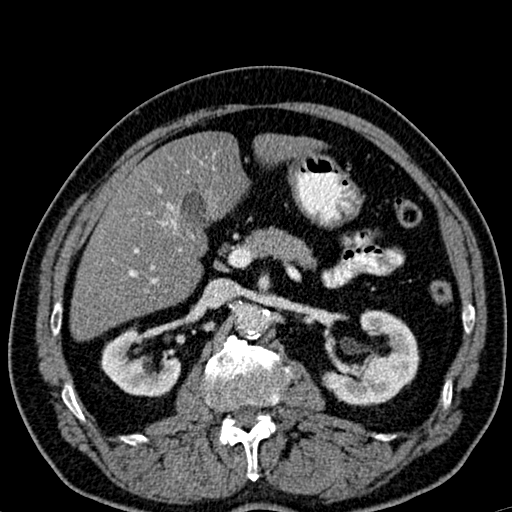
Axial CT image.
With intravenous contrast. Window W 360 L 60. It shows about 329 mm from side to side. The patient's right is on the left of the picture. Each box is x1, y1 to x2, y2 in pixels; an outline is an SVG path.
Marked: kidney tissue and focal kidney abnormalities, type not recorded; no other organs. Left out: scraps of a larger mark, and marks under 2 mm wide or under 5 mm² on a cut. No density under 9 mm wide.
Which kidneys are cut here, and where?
Right kidney tissue: outline M130 331H136L137 337L132 345L127 347V352L125 353V355L129 361L144 365V372L147 376L161 373L167 366V363L169 362H167L169 359H178L180 362V373L178 379L168 392L161 394L138 395L135 393L124 391L120 389L110 379L104 371L103 367L102 369V354L105 350L114 340Z; the slice crosses its mid portion. Left kidney tissue: outline M368 311H380L382 313L396 318L407 326L414 335V339L416 341L418 349L419 362L414 374L408 379L410 380L408 382L409 383L404 384V386L397 392L398 393L390 398L391 399H388L385 402L350 404L336 397L330 390L325 387L324 379L326 373H334L345 378H352L355 381H358L361 378L359 376L360 368L362 366L367 365H363L371 355L378 356L382 360L387 358L393 350L392 343L387 335L372 332L368 333L367 330L363 327L361 319L364 313Z, cut through its mid portion.
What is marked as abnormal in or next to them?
No focal abnormality is marked in the right kidney on this image.